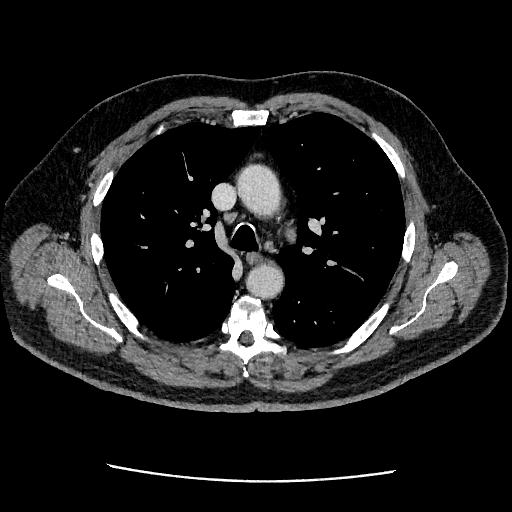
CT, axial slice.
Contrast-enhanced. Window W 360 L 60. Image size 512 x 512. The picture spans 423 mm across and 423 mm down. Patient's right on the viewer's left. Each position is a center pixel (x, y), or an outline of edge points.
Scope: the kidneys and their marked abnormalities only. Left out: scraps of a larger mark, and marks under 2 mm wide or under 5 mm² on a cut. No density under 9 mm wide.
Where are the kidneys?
This slice is roughly 18 cm above the level of the kidneys and shows no kidney.
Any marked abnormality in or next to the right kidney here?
No.
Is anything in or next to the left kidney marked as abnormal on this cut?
No.